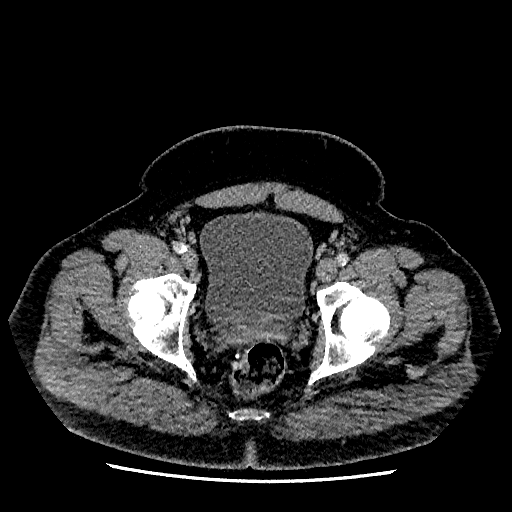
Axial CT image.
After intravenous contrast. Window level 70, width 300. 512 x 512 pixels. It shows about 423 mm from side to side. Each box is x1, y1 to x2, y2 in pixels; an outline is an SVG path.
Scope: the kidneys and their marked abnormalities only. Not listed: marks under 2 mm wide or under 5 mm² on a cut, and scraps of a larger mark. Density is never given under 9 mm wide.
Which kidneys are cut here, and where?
No kidney is on this slice, which lies roughly 13 cm below the level of the kidneys.
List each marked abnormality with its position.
None.